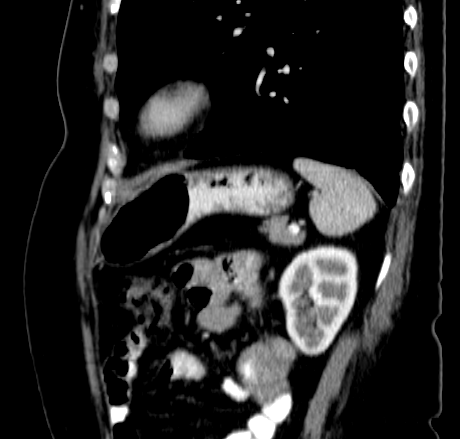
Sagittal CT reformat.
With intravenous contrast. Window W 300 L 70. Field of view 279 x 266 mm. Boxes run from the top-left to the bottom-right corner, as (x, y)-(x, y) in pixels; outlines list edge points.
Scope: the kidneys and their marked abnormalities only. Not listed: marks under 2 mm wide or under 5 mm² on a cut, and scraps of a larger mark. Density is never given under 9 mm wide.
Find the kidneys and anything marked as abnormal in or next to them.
Left kidney tissue: outline (321, 248) (336, 248) (347, 251) (354, 259) (357, 266) (358, 276) (357, 293) (350, 311) (345, 317) (330, 344) (317, 356) (308, 357) (294, 343) (287, 330) (285, 306) (280, 296) (279, 289) (281, 278) (291, 262) (299, 255) (309, 250).
The left kidney shows no marked abnormality here.